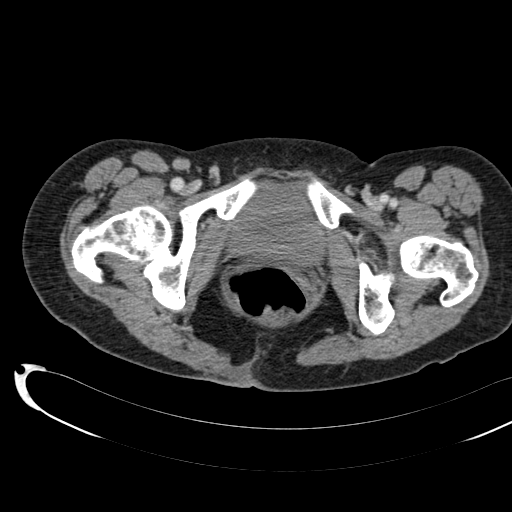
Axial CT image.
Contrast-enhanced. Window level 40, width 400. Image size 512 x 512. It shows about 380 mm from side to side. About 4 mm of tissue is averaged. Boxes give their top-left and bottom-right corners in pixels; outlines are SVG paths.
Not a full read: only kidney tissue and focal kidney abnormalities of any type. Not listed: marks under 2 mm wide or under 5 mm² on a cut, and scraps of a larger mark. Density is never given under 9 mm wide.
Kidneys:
The slice lies below the level of the kidneys, by roughly 22 cm; no kidney tissue is cut.